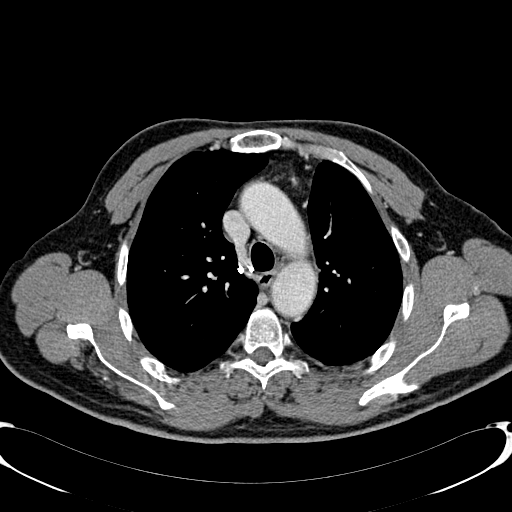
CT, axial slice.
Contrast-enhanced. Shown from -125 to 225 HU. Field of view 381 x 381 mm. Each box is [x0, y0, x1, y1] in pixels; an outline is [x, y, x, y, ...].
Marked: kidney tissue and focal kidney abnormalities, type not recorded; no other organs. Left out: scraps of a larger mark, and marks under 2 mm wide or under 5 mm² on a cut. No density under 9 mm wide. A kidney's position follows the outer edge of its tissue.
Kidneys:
The slice lies above the level of the kidneys, by about 21 cm; no kidney tissue is cut.